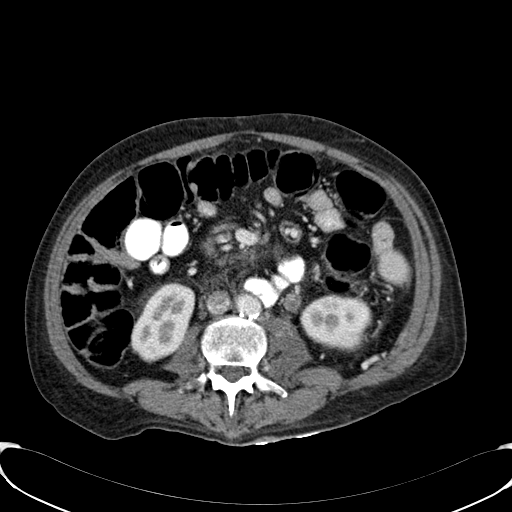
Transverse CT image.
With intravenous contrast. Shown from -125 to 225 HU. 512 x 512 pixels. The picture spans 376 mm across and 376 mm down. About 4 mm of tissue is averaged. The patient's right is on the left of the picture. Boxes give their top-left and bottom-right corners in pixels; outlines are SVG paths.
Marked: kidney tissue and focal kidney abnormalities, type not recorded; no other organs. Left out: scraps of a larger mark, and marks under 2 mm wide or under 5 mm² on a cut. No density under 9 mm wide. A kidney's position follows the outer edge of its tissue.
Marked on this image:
Right kidney tissue: outline M171 283L179 284L193 291L195 297L194 308L189 318L184 336L177 349L155 361H145L136 353L133 348L132 333L138 320L152 298L163 287Z, at the level of its lower third. Left kidney tissue: outline M325 298L355 300L364 304L367 307L369 311V321L360 333V342L355 347L345 348L320 341L311 336L305 330L302 318L304 312L314 302Z; the slice crosses its lower third.
No focal abnormality is marked in either kidney on this image.